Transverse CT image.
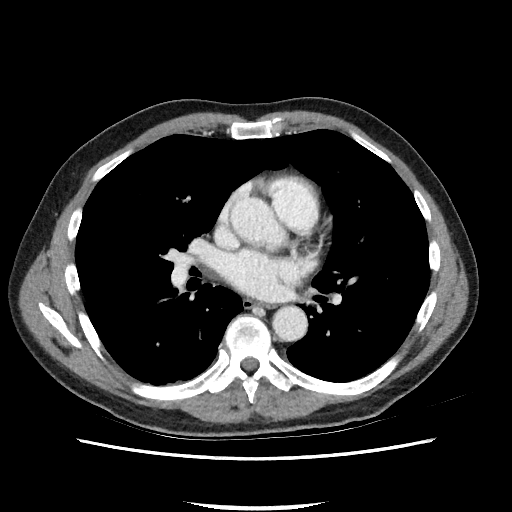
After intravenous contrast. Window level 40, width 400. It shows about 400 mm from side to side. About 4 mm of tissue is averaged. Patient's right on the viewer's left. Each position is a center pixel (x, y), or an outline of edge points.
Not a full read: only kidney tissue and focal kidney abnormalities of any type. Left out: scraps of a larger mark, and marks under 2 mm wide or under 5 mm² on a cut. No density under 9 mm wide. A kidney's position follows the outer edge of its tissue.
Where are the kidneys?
No kidney is on this slice, which lies about 12 cm above the level of the kidneys.
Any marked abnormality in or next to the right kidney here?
No.
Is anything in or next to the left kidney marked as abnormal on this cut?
No.